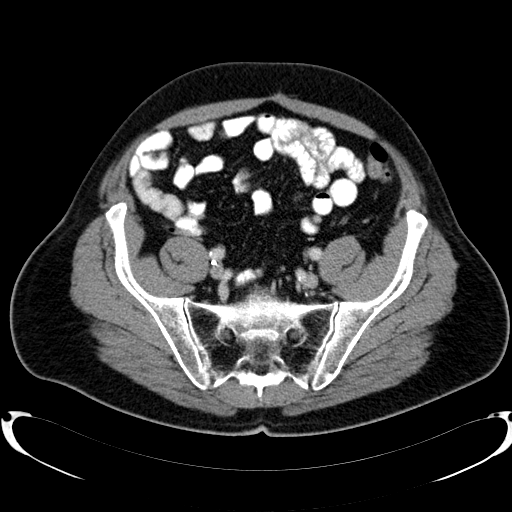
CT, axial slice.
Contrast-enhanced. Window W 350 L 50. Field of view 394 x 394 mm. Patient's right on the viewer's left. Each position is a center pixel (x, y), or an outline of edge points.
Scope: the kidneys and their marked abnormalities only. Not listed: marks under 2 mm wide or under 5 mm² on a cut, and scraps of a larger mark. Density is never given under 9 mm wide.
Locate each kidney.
The slice lies below the level of the kidneys, by about 9 cm; no kidney tissue is cut.
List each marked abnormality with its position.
None.